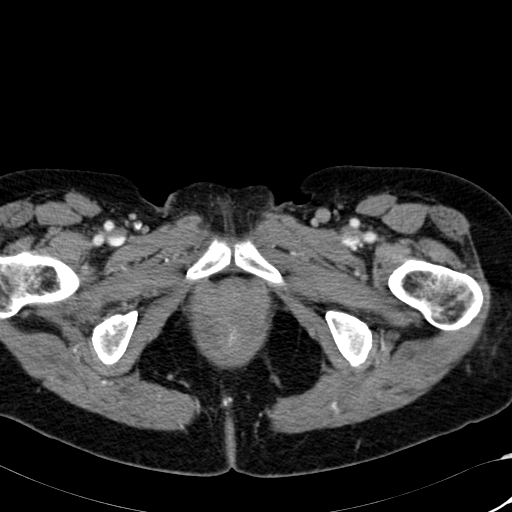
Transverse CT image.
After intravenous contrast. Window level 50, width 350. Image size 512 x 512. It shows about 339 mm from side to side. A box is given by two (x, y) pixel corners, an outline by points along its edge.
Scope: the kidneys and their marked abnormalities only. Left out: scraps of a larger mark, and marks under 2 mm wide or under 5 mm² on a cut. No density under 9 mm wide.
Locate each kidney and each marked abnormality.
This slice is about 20 cm below the level of the kidney and shows no kidney.